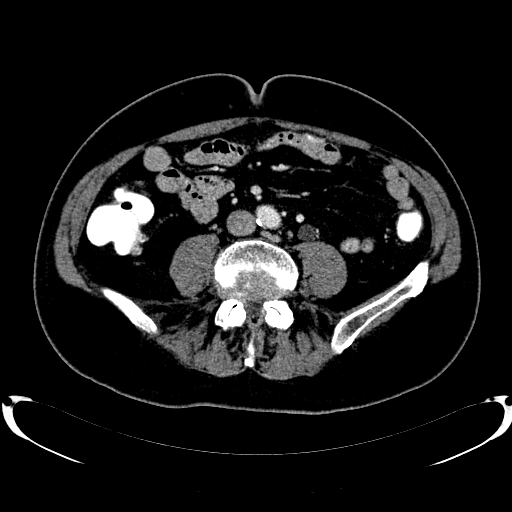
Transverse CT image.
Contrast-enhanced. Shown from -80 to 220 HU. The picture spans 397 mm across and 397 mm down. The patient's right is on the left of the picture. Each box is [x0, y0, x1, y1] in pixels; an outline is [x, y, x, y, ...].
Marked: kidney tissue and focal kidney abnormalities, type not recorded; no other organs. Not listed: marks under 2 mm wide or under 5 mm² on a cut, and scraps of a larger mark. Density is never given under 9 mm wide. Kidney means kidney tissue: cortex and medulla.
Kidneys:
No kidney is on this slice, which lies less than 3 cm below the level of the kidneys.